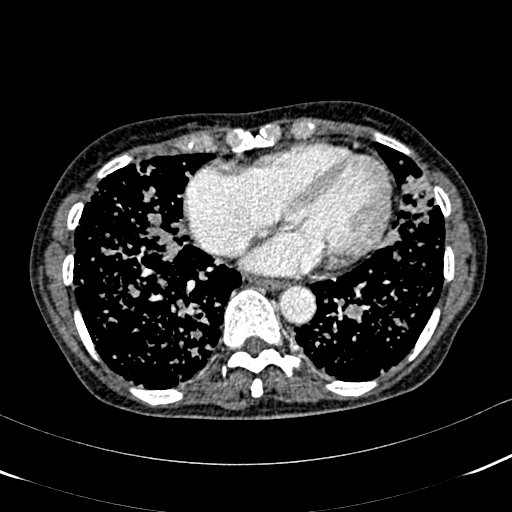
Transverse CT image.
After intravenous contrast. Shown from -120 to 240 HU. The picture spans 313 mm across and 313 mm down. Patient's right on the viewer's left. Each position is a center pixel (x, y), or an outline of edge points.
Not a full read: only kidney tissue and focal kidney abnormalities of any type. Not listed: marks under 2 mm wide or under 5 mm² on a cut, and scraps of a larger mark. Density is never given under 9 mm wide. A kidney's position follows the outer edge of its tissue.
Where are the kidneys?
The slice lies above the level of the kidneys, by roughly 6 cm; no kidney tissue is cut.
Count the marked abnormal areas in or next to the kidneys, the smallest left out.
None.